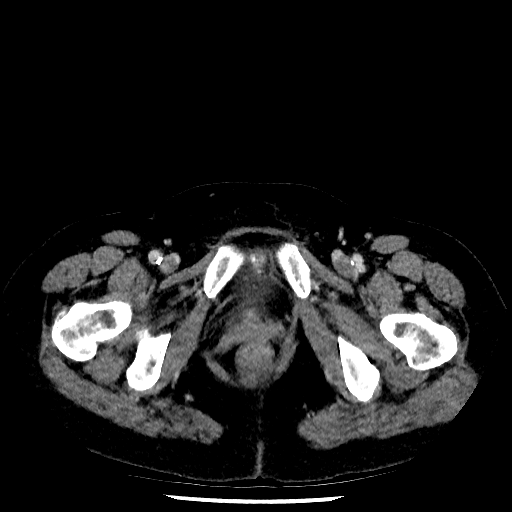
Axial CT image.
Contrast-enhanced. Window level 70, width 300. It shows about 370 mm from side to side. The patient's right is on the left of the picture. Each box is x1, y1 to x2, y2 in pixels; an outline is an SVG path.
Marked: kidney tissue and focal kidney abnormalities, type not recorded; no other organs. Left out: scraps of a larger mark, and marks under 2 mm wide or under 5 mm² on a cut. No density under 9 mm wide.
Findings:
This slice is about 17 cm below the level of the kidneys and shows no kidney.